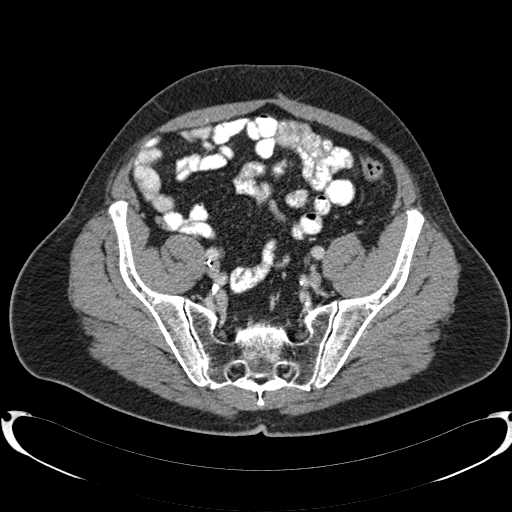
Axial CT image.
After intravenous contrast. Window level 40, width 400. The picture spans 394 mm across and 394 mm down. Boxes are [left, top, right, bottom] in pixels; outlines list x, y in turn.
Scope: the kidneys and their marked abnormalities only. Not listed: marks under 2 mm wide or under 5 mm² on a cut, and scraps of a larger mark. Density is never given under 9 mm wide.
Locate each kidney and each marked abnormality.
This slice is about 10 cm below the level of the kidneys and shows no kidney.